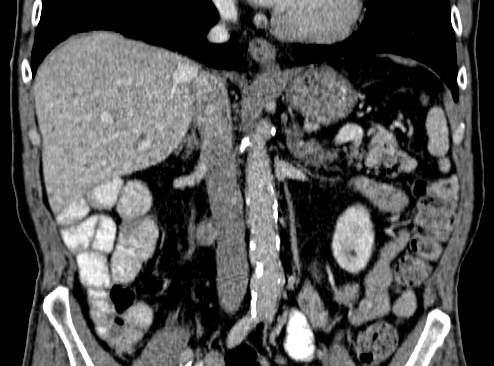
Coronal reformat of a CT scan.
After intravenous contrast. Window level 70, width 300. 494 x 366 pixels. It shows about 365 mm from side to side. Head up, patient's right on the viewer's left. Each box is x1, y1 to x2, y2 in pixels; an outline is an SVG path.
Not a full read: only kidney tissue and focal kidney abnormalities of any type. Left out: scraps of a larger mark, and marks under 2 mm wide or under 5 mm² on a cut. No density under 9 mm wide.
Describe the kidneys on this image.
No right kidney on this image. Left kidney tissue: outline M353 205H361L368 209L372 219L373 228L375 230V245L373 247L372 256L367 266L361 272H346L343 268L339 266L335 260L333 251L331 249V240L333 238L335 226L337 224L339 216Z.
- 0.6 x 0.4 cm focal abnormality of the left kidney, lower third, at x1=349 y1=251 x2=359 y2=259.